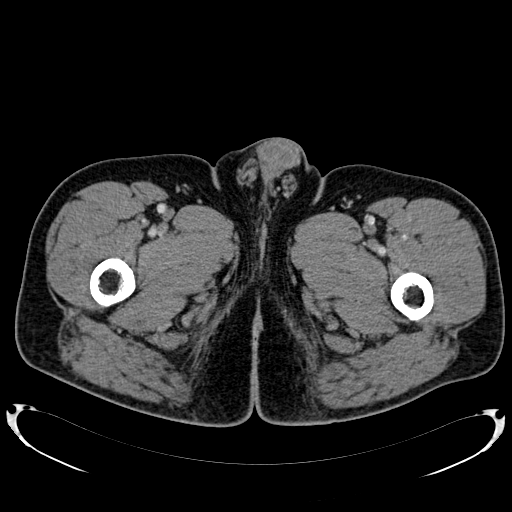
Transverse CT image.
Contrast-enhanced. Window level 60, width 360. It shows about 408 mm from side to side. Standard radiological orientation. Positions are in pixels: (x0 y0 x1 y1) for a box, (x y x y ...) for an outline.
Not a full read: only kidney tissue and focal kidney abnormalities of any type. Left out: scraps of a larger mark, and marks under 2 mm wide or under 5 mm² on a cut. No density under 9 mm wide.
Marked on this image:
The slice lies below the level of the kidneys, by roughly 23 cm; no kidney tissue is cut.